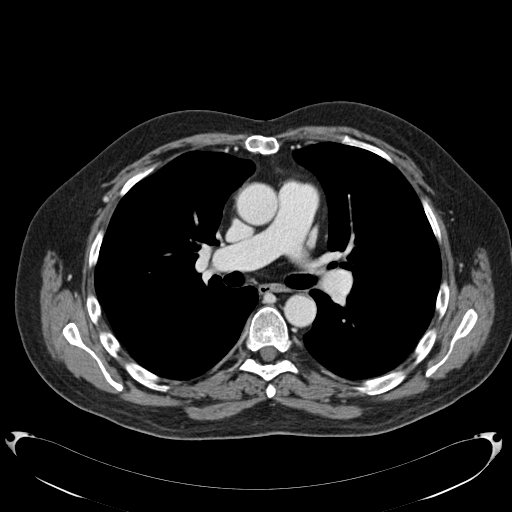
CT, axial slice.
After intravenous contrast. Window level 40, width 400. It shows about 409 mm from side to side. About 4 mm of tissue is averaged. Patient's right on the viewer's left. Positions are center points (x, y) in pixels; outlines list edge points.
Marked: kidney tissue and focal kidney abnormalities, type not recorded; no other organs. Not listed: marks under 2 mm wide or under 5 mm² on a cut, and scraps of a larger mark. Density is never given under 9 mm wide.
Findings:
This slice is about 13 cm above the level of the kidneys and shows no kidney.